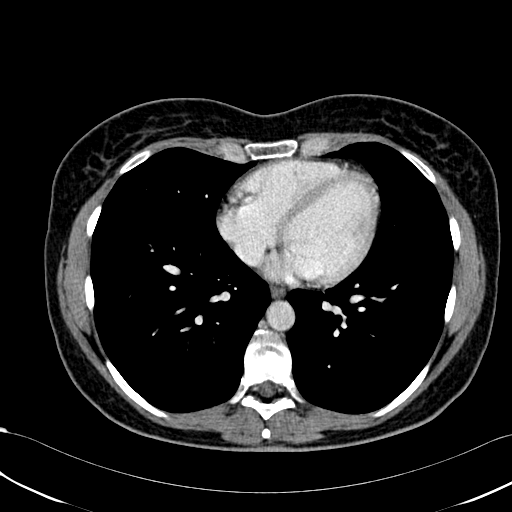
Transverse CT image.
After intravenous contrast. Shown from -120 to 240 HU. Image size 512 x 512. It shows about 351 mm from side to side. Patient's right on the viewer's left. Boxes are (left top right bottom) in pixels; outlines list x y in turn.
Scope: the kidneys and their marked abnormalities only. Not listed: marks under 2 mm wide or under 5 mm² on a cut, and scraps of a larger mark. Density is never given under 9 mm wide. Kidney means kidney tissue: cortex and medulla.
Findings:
No kidney is on this slice, which lies roughly 8 cm above the level of the kidneys.